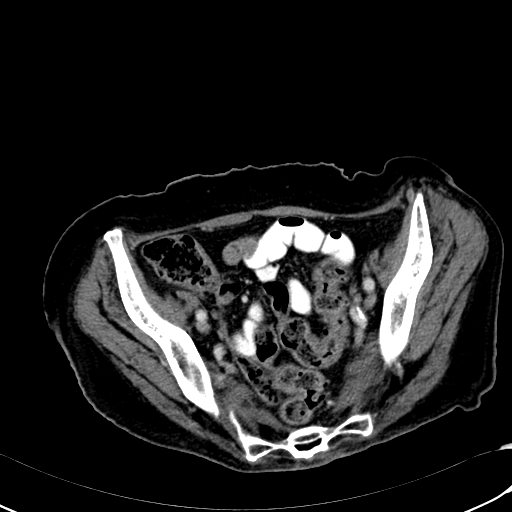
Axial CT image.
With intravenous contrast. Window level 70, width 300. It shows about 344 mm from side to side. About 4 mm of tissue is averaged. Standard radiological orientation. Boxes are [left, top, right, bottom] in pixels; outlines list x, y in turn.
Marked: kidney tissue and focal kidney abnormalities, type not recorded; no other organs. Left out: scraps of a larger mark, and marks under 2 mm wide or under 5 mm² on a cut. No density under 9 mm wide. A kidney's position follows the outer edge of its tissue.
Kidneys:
No kidney is on this slice, which lies roughly 10 cm below the level of the kidneys.